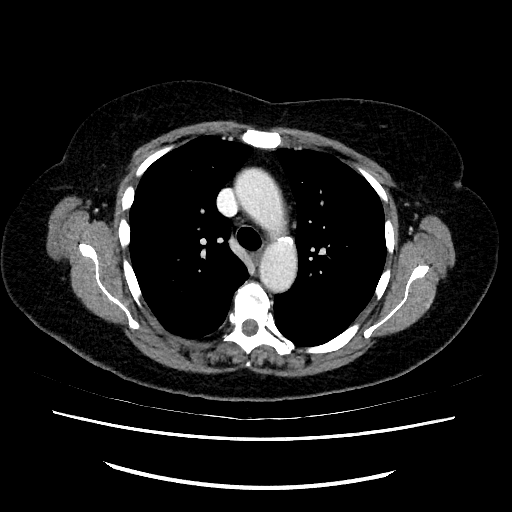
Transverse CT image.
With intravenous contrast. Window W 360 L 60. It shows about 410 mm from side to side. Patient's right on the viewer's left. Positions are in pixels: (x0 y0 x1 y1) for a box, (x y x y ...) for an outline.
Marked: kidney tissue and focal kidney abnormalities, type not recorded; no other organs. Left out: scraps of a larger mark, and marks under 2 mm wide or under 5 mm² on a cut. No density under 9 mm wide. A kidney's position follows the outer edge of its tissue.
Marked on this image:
The slice lies above the level of the kidneys, by roughly 16 cm; no kidney tissue is cut.